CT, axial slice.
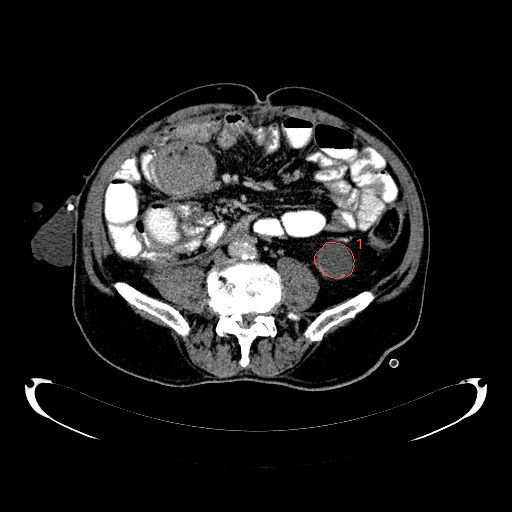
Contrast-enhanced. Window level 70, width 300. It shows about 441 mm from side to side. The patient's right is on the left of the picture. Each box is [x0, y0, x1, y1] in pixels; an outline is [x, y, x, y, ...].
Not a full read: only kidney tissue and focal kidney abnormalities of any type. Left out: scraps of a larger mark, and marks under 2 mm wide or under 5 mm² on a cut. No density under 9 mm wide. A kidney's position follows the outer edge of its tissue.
No right kidney on this image. Left kidney [311, 258, 337, 281], at the level of its lower pole.
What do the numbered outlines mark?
1. 3.3 x 2.8 cm abnormality of the left kidney, average density 20 HU.